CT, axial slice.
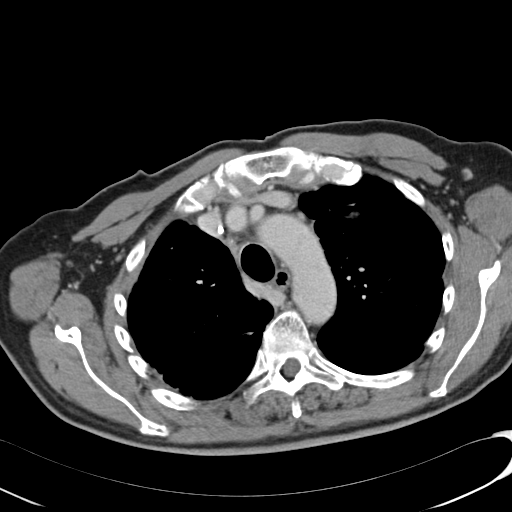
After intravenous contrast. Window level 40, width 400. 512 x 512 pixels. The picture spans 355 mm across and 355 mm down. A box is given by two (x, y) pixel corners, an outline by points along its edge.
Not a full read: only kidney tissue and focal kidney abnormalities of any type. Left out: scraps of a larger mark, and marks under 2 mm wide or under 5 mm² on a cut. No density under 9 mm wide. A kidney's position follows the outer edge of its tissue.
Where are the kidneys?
No kidney is on this slice, which lies about 19 cm above the level of the kidneys.
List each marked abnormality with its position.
None.